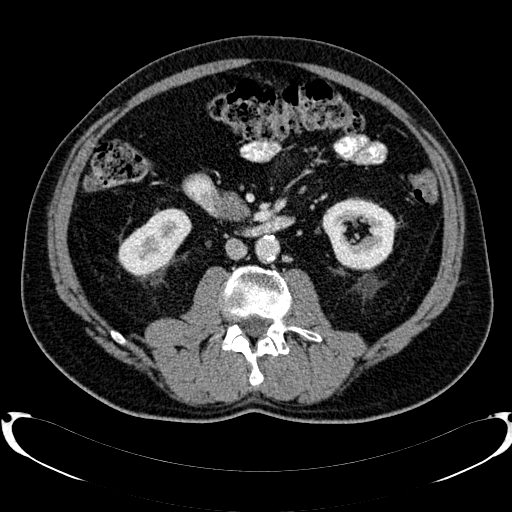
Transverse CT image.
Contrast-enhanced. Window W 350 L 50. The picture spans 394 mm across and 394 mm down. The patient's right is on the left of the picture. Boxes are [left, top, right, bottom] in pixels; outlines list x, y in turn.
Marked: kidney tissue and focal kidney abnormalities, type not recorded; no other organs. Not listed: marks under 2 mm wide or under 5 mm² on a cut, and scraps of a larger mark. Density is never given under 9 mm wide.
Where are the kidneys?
Right kidney tissue: [117, 207, 193, 278], cut through its lower third. Left kidney tissue: [321, 198, 396, 270], cut through its lower third.
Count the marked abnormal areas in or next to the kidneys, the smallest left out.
None.
No focal lesion is recorded in either kidney on this cut.